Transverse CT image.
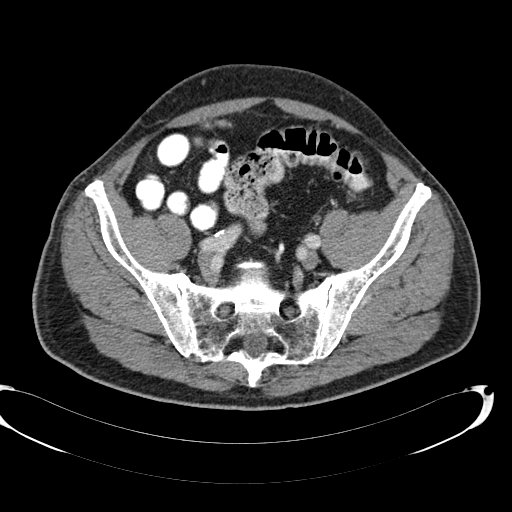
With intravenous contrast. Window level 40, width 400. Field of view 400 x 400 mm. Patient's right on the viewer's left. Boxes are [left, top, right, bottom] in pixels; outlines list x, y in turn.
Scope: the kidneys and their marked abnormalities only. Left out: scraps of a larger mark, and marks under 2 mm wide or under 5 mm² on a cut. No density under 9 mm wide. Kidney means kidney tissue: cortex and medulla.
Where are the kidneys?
This slice is roughly 9 cm below the level of the kidney and shows no kidney.
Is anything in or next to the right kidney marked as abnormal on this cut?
No.
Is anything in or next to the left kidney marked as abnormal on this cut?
No.